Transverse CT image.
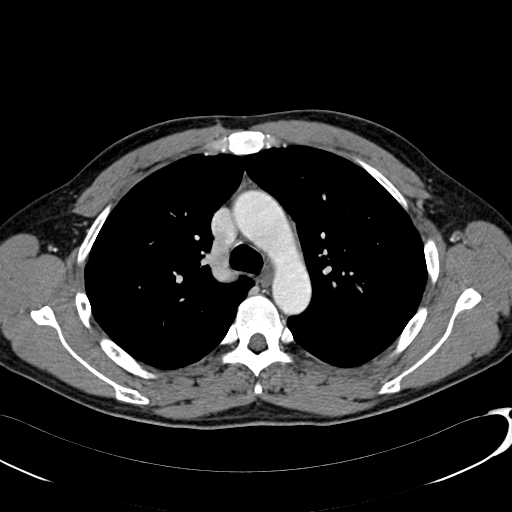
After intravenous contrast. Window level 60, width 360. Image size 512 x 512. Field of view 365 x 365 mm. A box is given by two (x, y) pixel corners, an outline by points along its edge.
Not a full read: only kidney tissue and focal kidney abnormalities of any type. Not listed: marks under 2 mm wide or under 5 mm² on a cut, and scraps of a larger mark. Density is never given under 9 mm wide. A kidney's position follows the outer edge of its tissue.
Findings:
The slice lies above the level of the kidneys, by roughly 20 cm; no kidney tissue is cut.